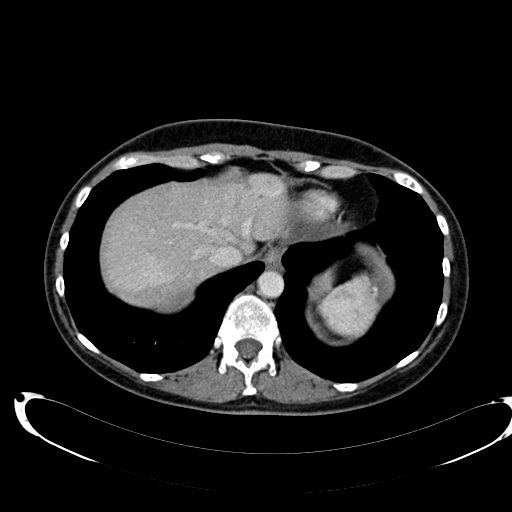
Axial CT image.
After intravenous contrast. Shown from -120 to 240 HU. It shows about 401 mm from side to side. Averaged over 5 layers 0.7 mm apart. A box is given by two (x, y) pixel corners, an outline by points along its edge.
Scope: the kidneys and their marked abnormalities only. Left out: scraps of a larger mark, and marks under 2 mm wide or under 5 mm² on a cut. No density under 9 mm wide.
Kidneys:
The slice lies above the level of the kidneys, by about 4 cm; no kidney tissue is cut.